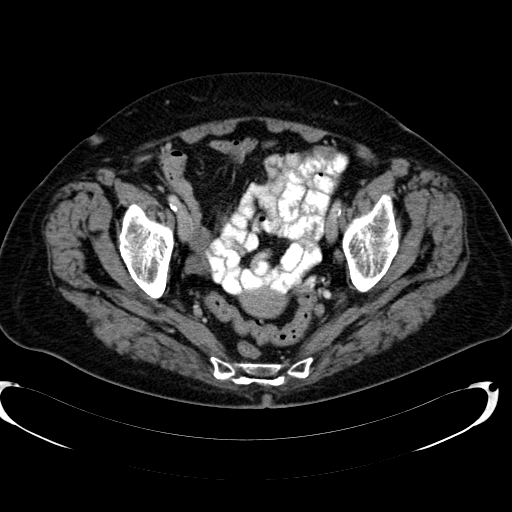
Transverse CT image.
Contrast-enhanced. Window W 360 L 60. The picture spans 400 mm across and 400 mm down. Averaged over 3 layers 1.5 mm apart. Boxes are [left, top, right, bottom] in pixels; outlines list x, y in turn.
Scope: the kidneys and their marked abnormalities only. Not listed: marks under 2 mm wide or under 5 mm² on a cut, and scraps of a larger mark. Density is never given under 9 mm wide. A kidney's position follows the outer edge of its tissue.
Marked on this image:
No kidney is on this slice, which lies about 10 cm below the level of the kidneys.